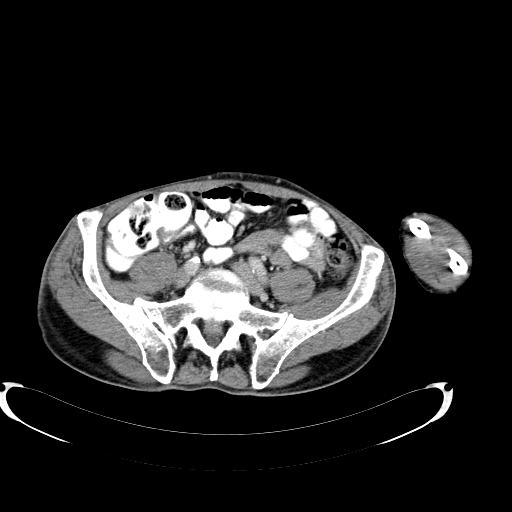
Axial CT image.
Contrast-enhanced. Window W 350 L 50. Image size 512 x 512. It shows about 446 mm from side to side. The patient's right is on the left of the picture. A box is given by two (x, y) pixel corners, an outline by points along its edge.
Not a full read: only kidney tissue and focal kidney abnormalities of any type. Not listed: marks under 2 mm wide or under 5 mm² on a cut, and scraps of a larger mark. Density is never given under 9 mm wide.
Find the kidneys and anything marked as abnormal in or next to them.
The slice lies below the level of the kidneys, by about 6 cm; no kidney tissue is cut.